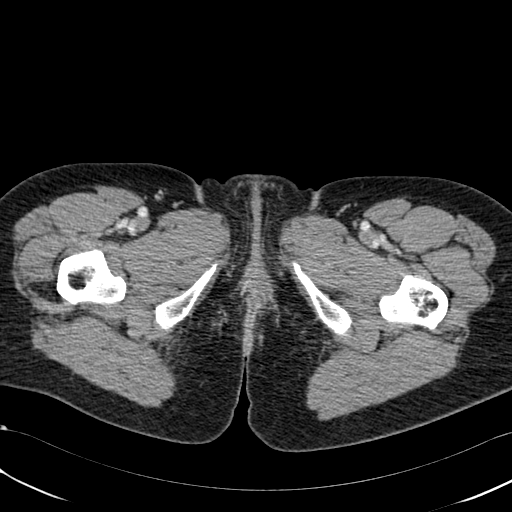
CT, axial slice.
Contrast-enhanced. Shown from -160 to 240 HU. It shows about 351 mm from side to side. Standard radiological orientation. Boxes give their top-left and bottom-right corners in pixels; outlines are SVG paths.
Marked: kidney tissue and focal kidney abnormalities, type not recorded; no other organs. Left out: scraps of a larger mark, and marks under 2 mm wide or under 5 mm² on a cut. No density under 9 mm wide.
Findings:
This slice is roughly 23 cm below the level of the kidneys and shows no kidney.